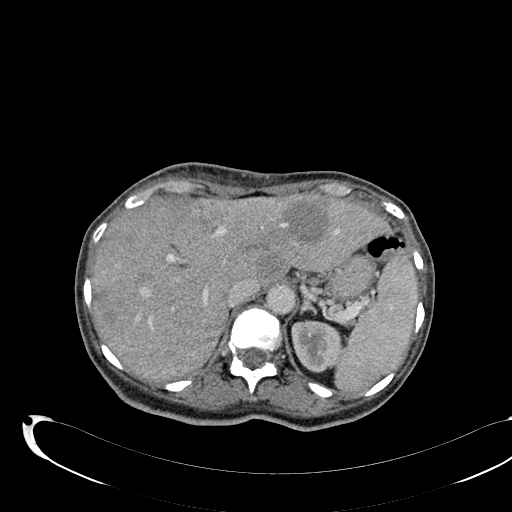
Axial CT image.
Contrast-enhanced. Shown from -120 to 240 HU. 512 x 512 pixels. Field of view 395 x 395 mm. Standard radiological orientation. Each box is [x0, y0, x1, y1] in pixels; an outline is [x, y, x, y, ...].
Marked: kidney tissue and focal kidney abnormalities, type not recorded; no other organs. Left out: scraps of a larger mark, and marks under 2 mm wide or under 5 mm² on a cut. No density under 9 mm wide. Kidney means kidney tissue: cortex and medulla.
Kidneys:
The right kidney is not seen on this cut. Left kidney tissue: outline [299, 322, 326, 324, 336, 331, 340, 339, 340, 352, 335, 363, 321, 370, 307, 368, 302, 363, 295, 352, 295, 345, 292, 336, 293, 328], cut through its upper pole.
No focal abnormality is marked in the left kidney on this image.